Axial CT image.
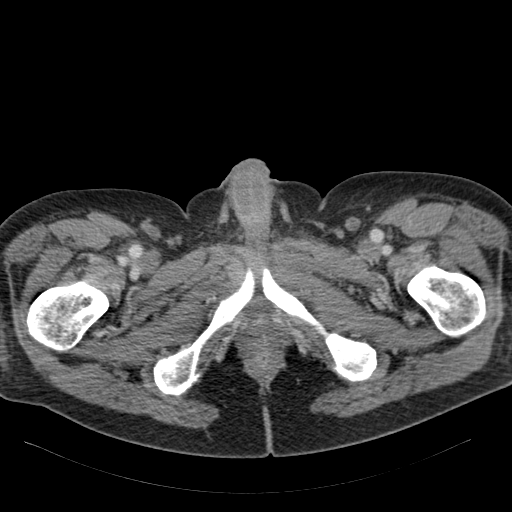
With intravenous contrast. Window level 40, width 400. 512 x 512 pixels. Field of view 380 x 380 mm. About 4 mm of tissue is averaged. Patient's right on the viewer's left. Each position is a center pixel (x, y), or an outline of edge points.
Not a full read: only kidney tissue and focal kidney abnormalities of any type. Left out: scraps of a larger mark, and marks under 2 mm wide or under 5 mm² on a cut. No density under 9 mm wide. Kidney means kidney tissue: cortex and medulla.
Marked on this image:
No kidney is on this slice, which lies about 21 cm below the level of the kidneys.